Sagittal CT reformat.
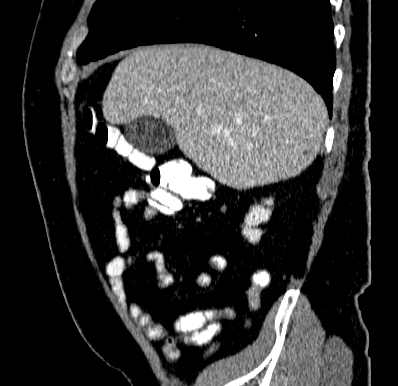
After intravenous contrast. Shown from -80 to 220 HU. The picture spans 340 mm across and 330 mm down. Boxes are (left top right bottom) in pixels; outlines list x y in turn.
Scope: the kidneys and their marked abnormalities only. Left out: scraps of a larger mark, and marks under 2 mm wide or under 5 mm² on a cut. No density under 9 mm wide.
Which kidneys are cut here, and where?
Right kidney tissue: (240 198 274 244).
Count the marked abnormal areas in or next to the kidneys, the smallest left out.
None.
No focal lesion is recorded in the right kidney on this cut.